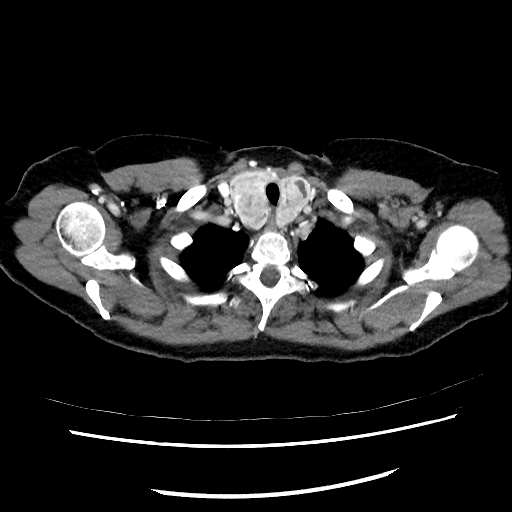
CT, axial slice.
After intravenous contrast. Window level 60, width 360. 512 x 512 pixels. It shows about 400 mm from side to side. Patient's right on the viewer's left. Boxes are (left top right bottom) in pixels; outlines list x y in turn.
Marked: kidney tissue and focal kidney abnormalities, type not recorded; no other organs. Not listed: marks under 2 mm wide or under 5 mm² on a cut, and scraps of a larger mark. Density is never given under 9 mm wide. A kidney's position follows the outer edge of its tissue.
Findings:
No kidney is on this slice, which lies roughly 23 cm above the level of the kidneys.